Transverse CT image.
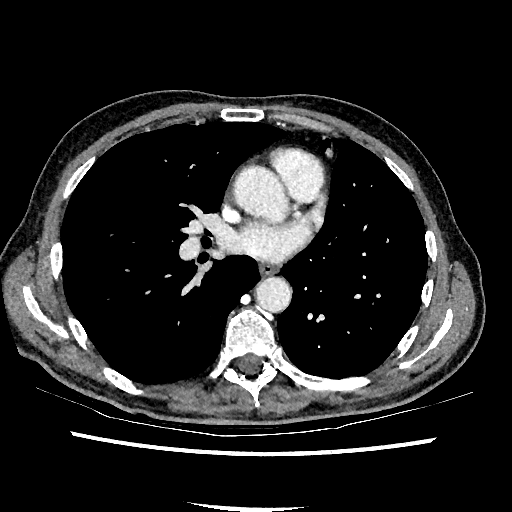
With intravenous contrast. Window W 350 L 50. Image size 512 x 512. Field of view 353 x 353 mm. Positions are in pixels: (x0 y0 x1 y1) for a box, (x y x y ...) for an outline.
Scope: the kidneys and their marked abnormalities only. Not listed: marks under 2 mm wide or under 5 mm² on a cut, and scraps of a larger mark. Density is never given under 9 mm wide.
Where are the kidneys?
No kidney is on this slice, which lies roughly 11 cm above the level of the kidneys.
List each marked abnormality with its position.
None.